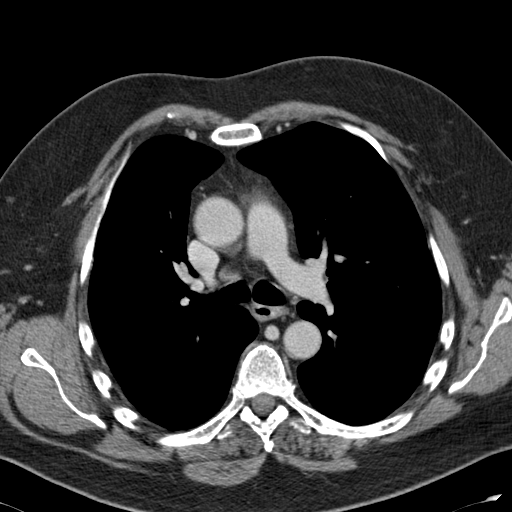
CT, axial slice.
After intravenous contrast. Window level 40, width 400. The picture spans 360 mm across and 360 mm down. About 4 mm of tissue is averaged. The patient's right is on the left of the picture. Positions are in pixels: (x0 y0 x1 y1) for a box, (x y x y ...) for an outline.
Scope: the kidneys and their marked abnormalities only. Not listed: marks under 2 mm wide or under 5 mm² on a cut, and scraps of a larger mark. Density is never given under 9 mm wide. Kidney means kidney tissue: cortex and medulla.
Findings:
The slice lies above the level of the kidneys, by roughly 16 cm; no kidney tissue is cut.